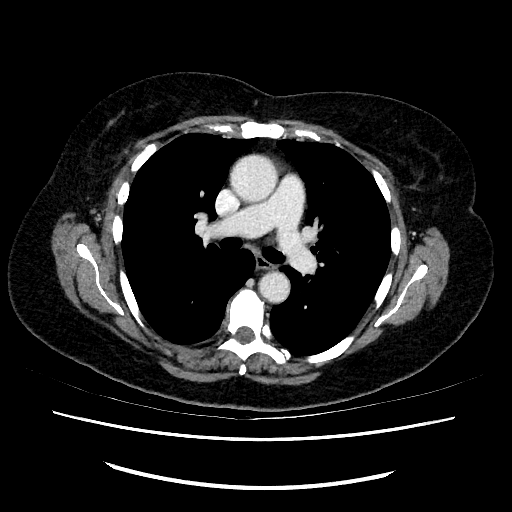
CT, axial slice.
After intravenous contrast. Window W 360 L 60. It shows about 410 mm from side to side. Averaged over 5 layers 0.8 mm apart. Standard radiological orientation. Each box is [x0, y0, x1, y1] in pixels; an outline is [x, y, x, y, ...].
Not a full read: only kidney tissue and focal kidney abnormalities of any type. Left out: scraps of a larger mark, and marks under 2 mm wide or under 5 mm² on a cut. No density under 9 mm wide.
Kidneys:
No kidney is on this slice, which lies roughly 14 cm above the level of the kidneys.